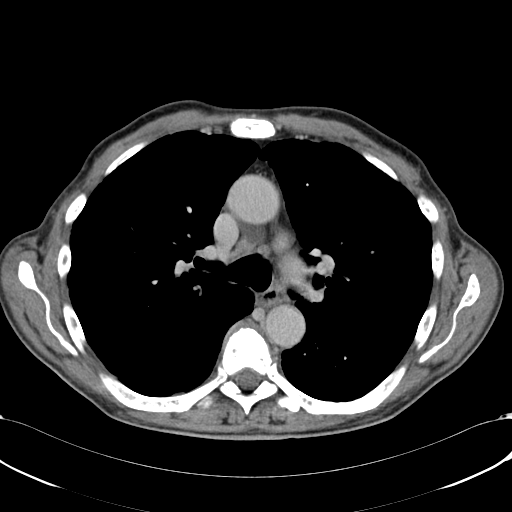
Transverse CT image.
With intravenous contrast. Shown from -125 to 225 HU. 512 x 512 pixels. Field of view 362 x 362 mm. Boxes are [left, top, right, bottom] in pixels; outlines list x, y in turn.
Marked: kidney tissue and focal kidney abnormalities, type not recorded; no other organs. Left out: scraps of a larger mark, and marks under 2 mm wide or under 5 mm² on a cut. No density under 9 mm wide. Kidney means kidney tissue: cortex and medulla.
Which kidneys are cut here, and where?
This slice is roughly 18 cm above the level of the kidneys and shows no kidney.
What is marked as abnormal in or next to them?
None.